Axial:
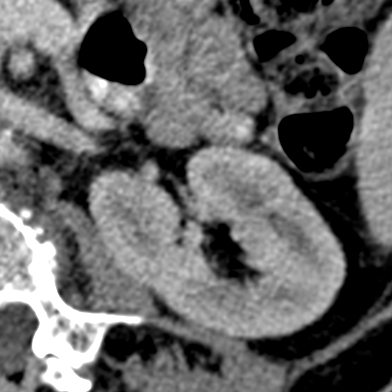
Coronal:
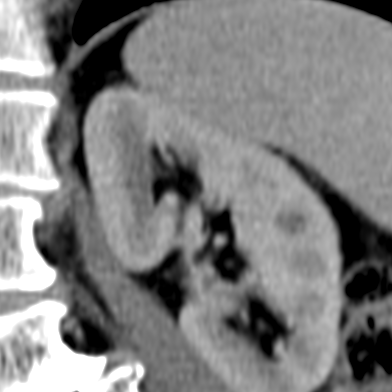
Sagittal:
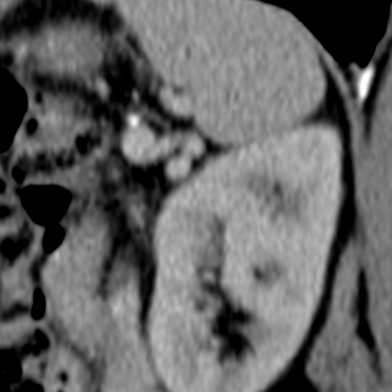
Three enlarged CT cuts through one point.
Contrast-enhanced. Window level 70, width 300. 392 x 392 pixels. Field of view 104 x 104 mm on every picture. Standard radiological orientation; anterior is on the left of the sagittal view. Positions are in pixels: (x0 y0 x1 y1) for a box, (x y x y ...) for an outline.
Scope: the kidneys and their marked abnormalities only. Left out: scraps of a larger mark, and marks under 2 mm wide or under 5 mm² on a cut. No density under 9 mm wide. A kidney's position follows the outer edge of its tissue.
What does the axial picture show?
Left kidney tissue: outline (213 146 242 146 247 151 267 157 279 166 296 186 296 189 313 206 316 214 327 228 341 242 346 253 346 274 329 310 320 319 295 333 287 333 284 336 230 336 227 333 219 333 204 327 182 316 162 302 149 283 129 274 112 257 95 223 95 218 92 215 92 204 89 200 90 185 98 177 110 171 125 171 128 174 133 174 153 185 170 199 179 215 179 225 174 237 176 242 187 247 214 277 242 288 253 285 260 277 259 270 240 251 232 232 221 221 201 215 196 210 190 195 187 164 194 154), at the level of its middle third.
No lesion is recorded in the left kidney on this cut.
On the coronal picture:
Left kidney tissue: outline (120 83 150 93 164 103 222 126 237 137 249 138 260 144 279 158 289 161 321 197 341 237 341 319 339 349 335 361 324 383 316 391 235 391 220 380 184 334 180 324 180 309 189 297 190 269 213 269 215 280 229 286 229 292 233 295 237 291 247 264 239 253 234 237 231 210 228 207 213 207 204 197 197 173 172 151 161 149 155 151 147 169 153 195 161 204 176 207 175 237 170 252 158 266 148 272 135 273 118 265 105 235 94 185 87 166 84 123 95 100 95 95).
The left kidney shows no marked lesion here.
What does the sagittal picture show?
Left kidney tissue: outline (306 124 323 124 333 127 342 148 342 159 340 163 341 198 336 213 336 225 333 231 327 272 321 298 304 338 304 344 274 383 264 391 169 391 159 377 149 348 148 320 153 305 157 272 155 235 158 220 170 195 186 177 199 170 207 161 256 139 273 137).
No lesion is recorded in the left kidney on this cut.